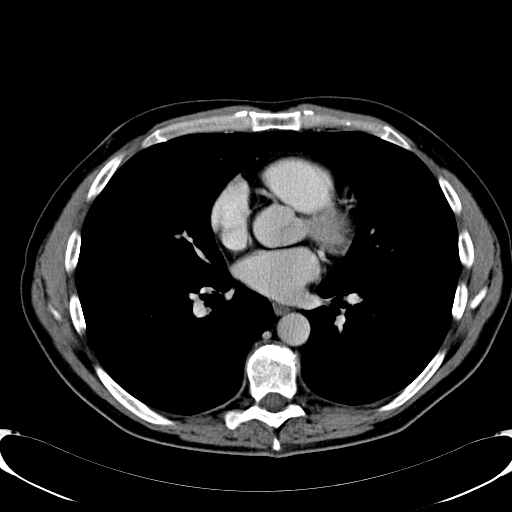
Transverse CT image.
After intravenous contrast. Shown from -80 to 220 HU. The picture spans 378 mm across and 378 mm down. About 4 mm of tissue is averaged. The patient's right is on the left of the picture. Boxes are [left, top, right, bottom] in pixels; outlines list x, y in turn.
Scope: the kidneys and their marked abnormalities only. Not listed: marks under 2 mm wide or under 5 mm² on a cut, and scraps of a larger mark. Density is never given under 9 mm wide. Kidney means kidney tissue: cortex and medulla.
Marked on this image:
This slice is about 13 cm above the level of the kidney and shows no kidney.